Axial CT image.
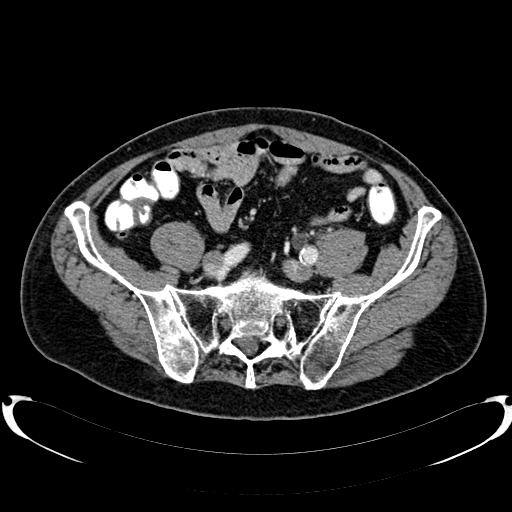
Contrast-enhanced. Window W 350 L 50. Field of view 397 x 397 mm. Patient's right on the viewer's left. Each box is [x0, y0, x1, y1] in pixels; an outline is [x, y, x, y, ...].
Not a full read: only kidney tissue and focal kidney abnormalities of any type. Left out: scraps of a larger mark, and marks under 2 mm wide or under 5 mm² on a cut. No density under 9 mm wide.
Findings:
The slice lies below the level of the kidneys, by roughly 7 cm; no kidney tissue is cut.